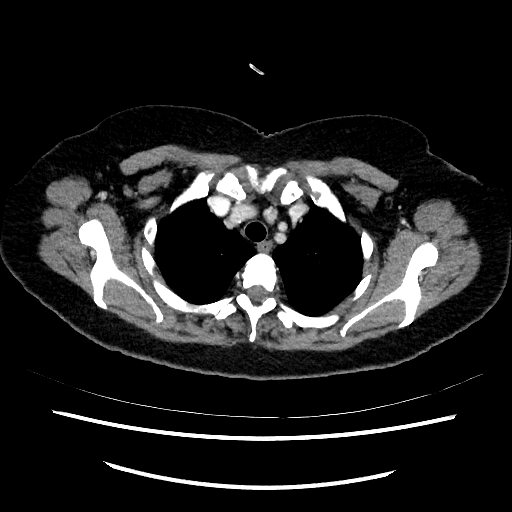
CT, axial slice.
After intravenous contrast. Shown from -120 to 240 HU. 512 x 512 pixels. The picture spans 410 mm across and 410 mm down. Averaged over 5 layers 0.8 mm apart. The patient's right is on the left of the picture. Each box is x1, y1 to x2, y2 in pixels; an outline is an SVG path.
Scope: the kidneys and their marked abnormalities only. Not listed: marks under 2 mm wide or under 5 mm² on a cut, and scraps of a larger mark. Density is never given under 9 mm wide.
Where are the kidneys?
This slice is about 21 cm above the level of the kidneys and shows no kidney.
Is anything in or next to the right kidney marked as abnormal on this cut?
No.
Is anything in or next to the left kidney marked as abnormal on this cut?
No.